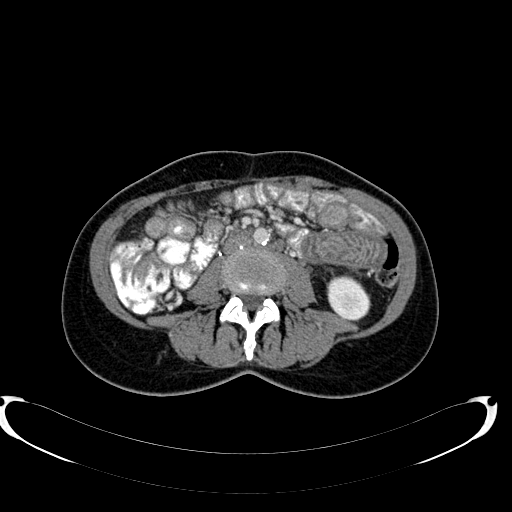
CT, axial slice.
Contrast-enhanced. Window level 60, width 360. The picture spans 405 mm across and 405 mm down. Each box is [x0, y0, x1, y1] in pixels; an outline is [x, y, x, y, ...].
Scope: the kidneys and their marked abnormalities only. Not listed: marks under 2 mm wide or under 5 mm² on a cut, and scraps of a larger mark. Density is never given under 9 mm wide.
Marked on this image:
No right kidney on this image. Left kidney tissue: outline [343, 278, 352, 278, 361, 287, 367, 296, 368, 310, 362, 317, 358, 319, 351, 320, 341, 316, 331, 307, 327, 296, 329, 283, 333, 280], cut through its lower pole.
The left kidney shows no marked focal abnormality here.